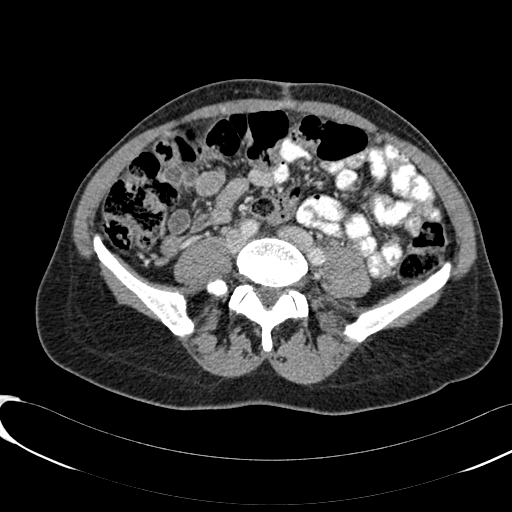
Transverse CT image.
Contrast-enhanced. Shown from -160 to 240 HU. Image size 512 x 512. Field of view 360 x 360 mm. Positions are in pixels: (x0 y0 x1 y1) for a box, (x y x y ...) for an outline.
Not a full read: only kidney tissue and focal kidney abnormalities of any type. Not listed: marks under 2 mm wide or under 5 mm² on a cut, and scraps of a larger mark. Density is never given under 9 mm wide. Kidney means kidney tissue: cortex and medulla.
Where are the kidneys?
The slice lies below the level of the kidneys, by roughly 3 cm; no kidney tissue is cut.
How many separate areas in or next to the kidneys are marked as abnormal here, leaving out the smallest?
None.